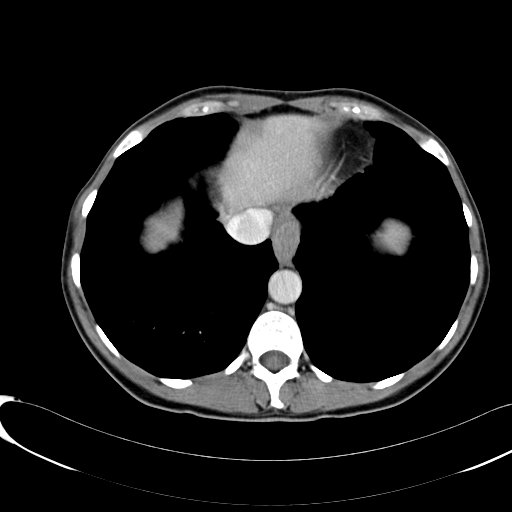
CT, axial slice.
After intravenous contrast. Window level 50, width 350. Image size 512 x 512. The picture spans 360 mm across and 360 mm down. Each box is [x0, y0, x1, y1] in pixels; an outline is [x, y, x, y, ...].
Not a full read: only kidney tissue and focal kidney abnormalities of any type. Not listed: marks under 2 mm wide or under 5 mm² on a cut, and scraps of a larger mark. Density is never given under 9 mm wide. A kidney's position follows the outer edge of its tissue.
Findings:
The slice lies above the level of the kidneys, by less than 3 cm; no kidney tissue is cut.